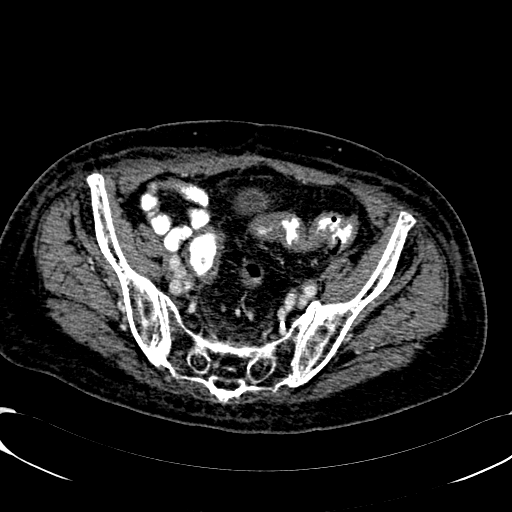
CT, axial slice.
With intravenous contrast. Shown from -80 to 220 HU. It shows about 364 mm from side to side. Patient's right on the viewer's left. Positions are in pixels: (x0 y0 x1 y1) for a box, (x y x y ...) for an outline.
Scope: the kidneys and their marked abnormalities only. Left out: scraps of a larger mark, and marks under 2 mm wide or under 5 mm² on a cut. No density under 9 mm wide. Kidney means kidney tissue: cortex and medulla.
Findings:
No kidney is on this slice, which lies roughly 8 cm below the level of the kidneys.